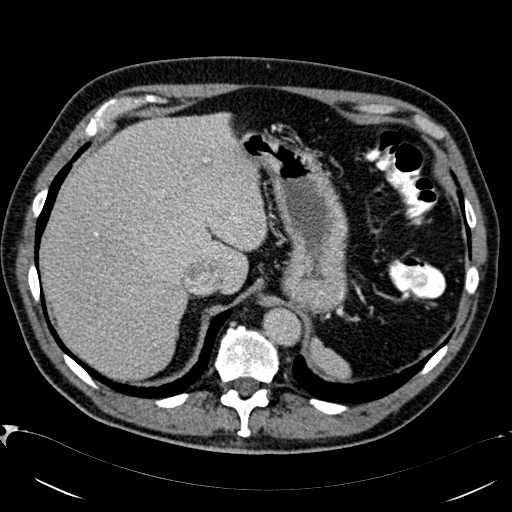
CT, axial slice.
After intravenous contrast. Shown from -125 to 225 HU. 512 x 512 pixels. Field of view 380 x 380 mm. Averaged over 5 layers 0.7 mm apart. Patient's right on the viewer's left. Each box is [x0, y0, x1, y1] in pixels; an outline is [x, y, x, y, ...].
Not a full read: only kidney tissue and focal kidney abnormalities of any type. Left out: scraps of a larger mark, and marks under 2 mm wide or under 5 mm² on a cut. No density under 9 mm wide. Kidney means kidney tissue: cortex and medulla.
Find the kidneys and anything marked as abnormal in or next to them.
No kidney is on this slice, which lies roughly 3 cm above the level of the kidney.